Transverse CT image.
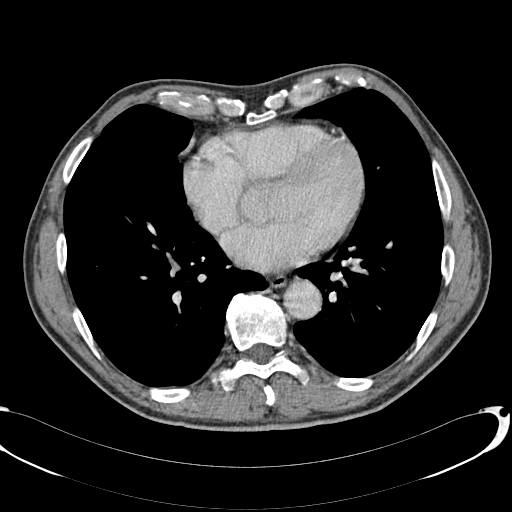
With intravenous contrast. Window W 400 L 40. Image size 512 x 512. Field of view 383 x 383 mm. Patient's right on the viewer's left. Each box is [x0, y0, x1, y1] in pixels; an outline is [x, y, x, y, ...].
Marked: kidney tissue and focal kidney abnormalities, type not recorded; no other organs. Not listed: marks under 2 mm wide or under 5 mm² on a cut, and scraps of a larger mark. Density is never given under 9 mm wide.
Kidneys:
No kidney is on this slice, which lies about 11 cm above the level of the kidneys.